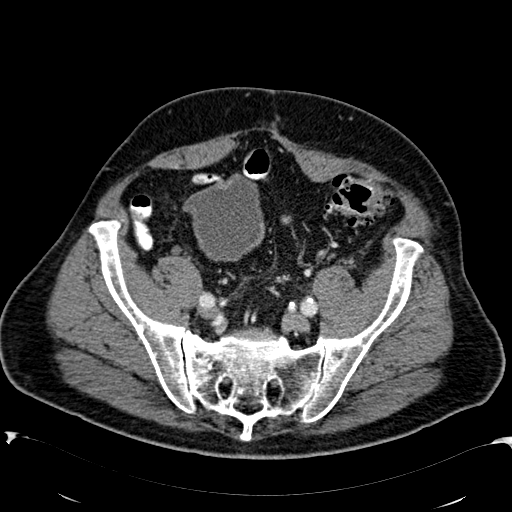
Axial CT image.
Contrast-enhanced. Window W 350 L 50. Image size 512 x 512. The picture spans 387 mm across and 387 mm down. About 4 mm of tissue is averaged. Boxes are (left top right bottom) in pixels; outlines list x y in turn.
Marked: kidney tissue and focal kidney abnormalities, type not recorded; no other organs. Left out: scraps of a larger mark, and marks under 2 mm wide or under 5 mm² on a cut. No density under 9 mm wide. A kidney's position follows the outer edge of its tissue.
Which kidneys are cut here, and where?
This slice is about 10 cm below the level of the kidneys and shows no kidney.
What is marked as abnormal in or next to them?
None.